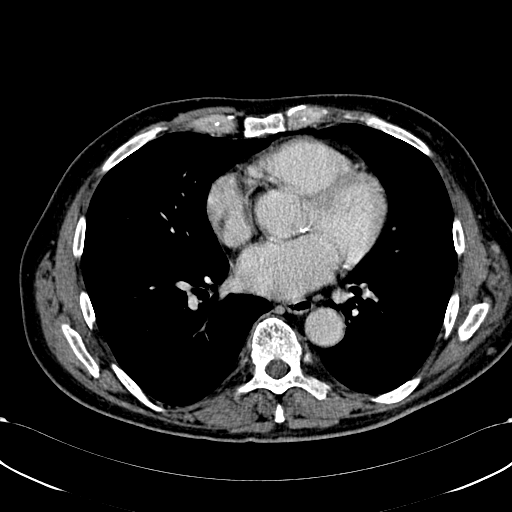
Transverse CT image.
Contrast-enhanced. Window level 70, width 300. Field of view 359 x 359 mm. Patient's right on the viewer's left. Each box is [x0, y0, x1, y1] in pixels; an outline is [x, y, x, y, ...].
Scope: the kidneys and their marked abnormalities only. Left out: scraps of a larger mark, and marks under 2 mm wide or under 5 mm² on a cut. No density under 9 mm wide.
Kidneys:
The slice lies above the level of the kidneys, by roughly 13 cm; no kidney tissue is cut.